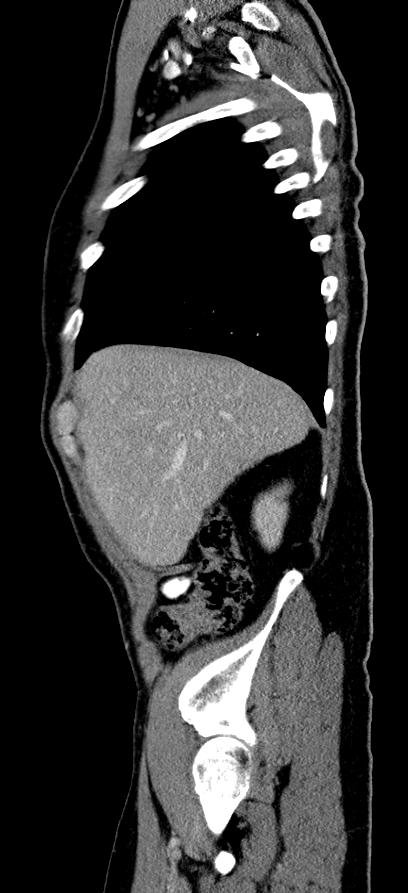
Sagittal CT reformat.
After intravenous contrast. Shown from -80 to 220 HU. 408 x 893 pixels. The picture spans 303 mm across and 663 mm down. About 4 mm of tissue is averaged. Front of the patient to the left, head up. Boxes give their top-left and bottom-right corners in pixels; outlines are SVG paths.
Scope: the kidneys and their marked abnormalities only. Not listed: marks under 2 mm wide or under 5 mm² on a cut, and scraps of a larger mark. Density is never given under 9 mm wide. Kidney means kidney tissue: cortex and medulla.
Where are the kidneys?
Right kidney x1=252 y1=483 x2=291 y2=552.
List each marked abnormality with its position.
No focal lesion is recorded in the right kidney on this cut.